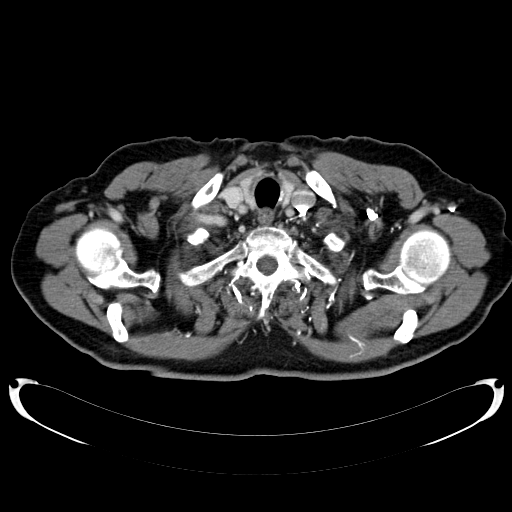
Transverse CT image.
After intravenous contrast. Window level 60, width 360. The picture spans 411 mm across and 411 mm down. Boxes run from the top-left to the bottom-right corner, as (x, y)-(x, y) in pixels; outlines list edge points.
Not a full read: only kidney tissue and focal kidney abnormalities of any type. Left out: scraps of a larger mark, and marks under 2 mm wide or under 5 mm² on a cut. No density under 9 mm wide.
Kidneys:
No kidney is on this slice, which lies about 27 cm above the level of the kidneys.